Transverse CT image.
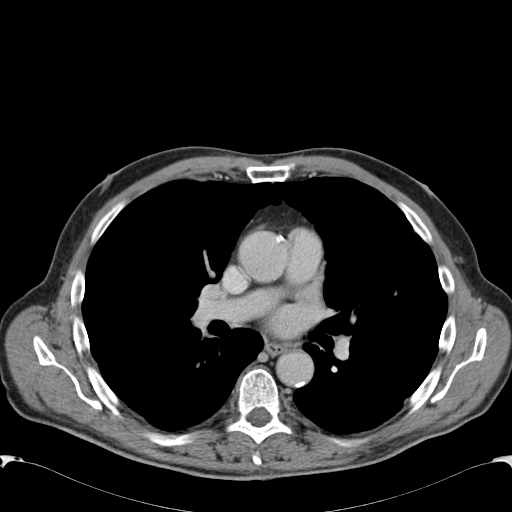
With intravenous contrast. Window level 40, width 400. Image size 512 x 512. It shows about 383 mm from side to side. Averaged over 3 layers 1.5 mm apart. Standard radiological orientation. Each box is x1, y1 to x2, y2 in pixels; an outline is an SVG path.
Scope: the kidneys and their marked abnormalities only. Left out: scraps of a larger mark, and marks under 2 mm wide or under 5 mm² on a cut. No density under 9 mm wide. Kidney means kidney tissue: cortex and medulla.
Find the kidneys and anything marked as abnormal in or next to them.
No kidney is on this slice, which lies roughly 13 cm above the level of the kidneys.